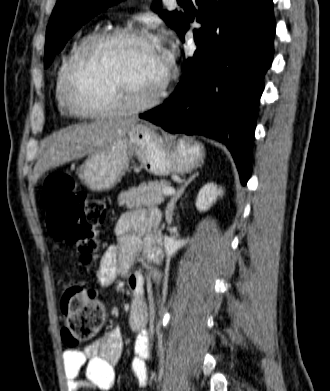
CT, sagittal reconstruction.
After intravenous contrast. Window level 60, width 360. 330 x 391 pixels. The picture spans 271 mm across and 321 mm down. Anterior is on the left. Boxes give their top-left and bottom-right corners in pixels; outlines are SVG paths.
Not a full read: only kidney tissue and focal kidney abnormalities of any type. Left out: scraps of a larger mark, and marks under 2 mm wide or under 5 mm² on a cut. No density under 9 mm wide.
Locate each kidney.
Left kidney x1=195 y1=183 x2=221 y2=212.
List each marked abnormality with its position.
No focal abnormality is recorded in the left kidney on this cut.